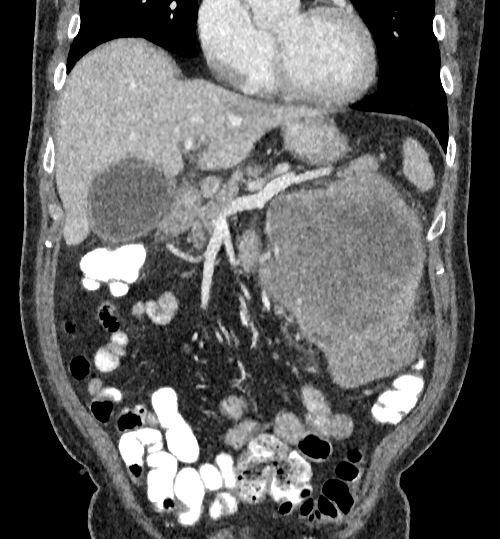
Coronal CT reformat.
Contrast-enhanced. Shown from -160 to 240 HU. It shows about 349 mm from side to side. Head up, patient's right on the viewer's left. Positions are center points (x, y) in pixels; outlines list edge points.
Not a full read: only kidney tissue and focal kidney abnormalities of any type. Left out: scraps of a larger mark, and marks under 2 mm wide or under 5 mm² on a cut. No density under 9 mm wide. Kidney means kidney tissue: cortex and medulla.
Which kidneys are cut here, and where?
No right kidney on this image. On the left, this cut meets only the abnormality; it joins the kidney tissue on other slices.
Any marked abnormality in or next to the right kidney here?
No.
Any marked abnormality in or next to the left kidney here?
Yes. 15.1 x 11.6 cm abnormality of the left kidney, outline (358, 172) (379, 172) (383, 178) (388, 178) (390, 186) (402, 198) (403, 202) (415, 213) (417, 220) (420, 251) (424, 254) (424, 258) (421, 264) (421, 273) (416, 305) (418, 343) (416, 345) (416, 350) (412, 361) (406, 368) (396, 373) (380, 377) (355, 386) (346, 387) (338, 383) (334, 379) (330, 362) (327, 357) (315, 344) (299, 331) (296, 325) (290, 323) (292, 319) (289, 315) (274, 302) (271, 296) (268, 283) (262, 280) (263, 278) (260, 272) (262, 270) (261, 263) (266, 260) (263, 257) (266, 257) (267, 252) (275, 248) (272, 246) (267, 246) (268, 213) (271, 203) (289, 194) (303, 193) (307, 191) (319, 191) (326, 189) (342, 178) (344, 174); attenuation near 55 HU.